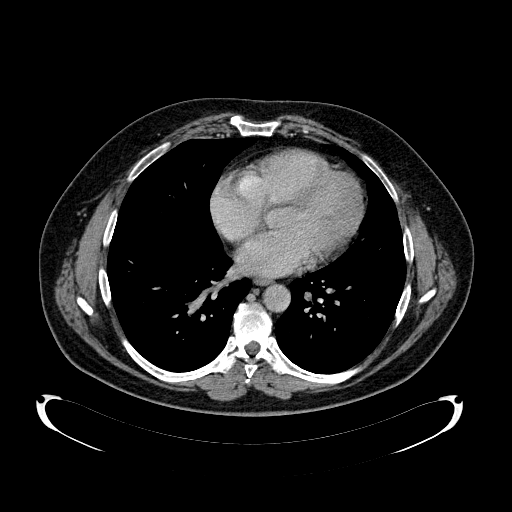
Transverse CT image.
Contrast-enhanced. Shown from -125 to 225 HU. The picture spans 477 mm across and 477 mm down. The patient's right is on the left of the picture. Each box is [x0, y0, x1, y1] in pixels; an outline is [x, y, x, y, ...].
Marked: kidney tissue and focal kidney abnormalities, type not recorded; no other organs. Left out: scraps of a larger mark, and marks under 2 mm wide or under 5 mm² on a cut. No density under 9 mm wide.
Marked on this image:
This slice is roughly 11 cm above the level of the kidneys and shows no kidney.